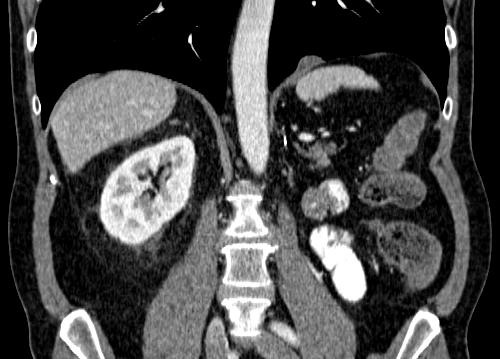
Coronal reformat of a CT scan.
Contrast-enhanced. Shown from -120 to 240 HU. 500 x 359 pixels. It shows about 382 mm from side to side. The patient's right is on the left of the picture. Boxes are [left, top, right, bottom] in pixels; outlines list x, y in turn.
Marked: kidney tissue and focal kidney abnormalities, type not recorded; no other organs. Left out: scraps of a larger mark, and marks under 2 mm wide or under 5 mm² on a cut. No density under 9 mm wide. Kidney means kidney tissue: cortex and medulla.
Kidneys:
Right kidney tissue: outline [172, 136, 188, 136, 191, 138, 194, 144, 195, 165, 194, 170, 192, 172, 191, 189, 190, 194, 188, 196, 188, 200, 181, 212, 174, 216, 153, 236, 151, 236, 142, 246, 132, 247, 117, 240, 113, 236, 111, 236, 106, 230, 105, 225, 99, 216, 99, 205, 101, 203, 103, 189, 111, 173, 133, 153, 136, 153, 149, 145, 156, 145]. There is no left kidney.